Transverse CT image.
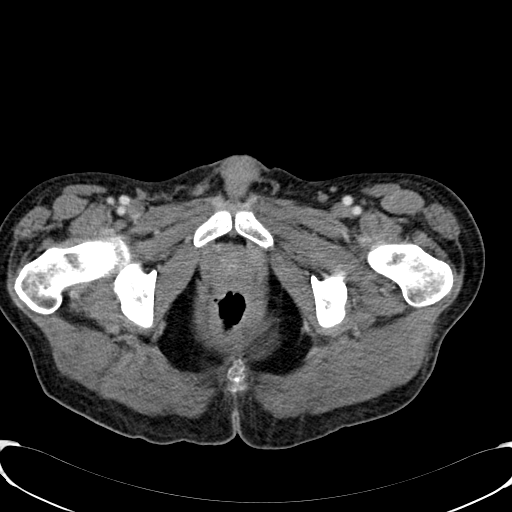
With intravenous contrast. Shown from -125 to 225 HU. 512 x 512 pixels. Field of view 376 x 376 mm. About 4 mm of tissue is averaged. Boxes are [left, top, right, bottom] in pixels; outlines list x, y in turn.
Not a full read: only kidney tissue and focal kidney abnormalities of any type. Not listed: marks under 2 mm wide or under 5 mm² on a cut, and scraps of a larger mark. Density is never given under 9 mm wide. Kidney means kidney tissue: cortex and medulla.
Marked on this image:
This slice is about 19 cm below the level of the kidneys and shows no kidney.